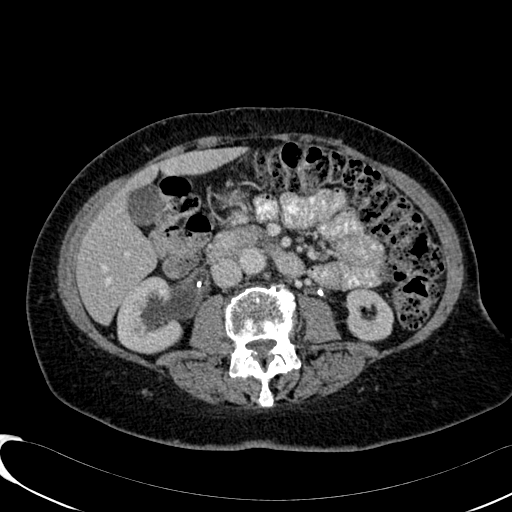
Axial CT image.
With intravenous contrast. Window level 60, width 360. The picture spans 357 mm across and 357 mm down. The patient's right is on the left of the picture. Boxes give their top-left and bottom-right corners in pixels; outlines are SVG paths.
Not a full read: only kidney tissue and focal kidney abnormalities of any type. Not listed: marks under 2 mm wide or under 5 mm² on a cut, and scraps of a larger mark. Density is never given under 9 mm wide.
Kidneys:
Right kidney tissue: outline M150 277H159L164 279L163 280L168 284L169 287V300H160L158 297L149 298L151 299L143 309L141 316L145 320L146 326L151 330L156 329L163 326L169 321L175 320L183 329V334L179 341L173 344L172 346L167 347L165 350L154 351L153 353H142L141 351L129 349L124 344H121L118 338L117 320L121 304L123 303L125 298L142 281L147 280Z. Left kidney tissue: outline M356 289H366L374 291L375 293L379 294L392 308L394 312V324L392 331L390 332L389 336L384 338L383 340L364 341L357 337L355 334L351 333L349 325L347 324V318L349 317L350 313L349 308L347 307V297L351 293L350 291Z, cut through its lower pole.
No abnormality is recorded in either kidney on this cut.